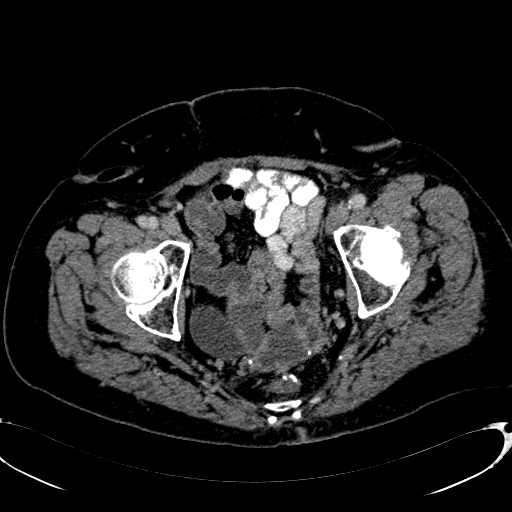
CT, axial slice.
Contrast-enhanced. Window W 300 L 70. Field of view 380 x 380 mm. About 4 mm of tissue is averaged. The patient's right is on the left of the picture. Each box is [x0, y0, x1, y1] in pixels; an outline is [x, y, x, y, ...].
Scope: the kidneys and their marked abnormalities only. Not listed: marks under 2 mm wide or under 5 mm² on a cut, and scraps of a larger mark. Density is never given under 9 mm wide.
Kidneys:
This slice is about 11 cm below the level of the kidneys and shows no kidney.